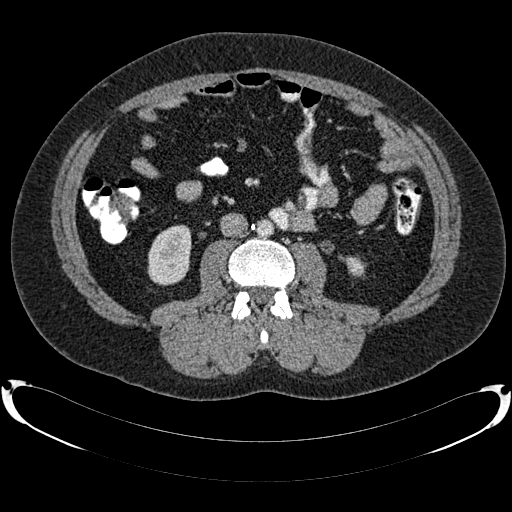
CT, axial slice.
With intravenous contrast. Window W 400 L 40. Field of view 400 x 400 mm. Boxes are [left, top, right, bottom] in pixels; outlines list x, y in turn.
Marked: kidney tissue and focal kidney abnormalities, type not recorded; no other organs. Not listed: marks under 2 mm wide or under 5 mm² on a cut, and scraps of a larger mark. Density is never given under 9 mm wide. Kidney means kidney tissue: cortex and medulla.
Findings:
Right kidney [146, 223, 193, 287], cut through its lower pole. Left kidney [342, 254, 368, 280], at the level of its lower pole.
No focal abnormality is marked in either kidney on this image.